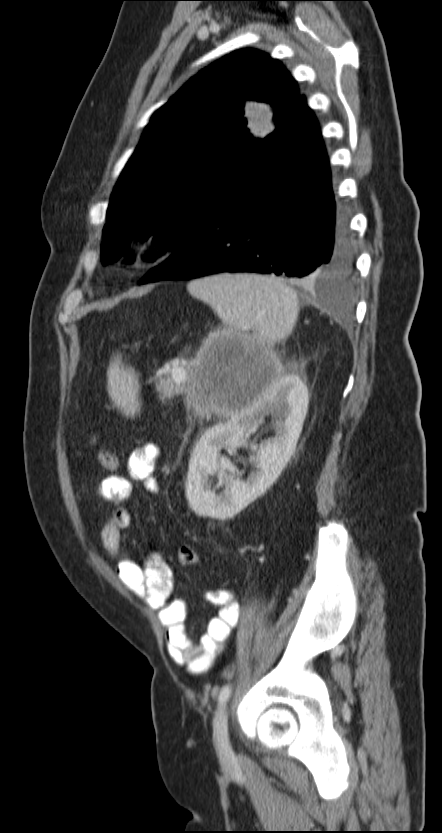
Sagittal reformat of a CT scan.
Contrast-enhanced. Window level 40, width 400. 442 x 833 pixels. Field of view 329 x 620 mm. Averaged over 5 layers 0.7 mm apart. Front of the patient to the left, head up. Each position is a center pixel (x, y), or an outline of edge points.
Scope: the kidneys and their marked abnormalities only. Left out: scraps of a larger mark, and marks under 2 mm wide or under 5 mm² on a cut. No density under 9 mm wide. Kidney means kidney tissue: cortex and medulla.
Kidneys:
Left kidney tissue: outline (284, 375) (296, 375) (300, 379) (303, 379) (307, 384) (308, 392) (310, 395) (310, 400) (308, 402) (307, 415) (303, 423) (302, 431) (300, 433) (295, 454) (291, 458) (291, 460) (275, 483) (262, 496) (254, 500) (251, 504) (249, 504) (232, 520) (213, 520) (207, 517) (197, 515) (190, 508) (186, 495) (186, 481) (189, 470) (189, 463) (197, 443) (210, 427) (213, 427) (217, 424) (227, 423) (231, 420) (232, 417) (239, 417) (245, 409) (262, 396) (274, 379) (279, 379).
[{"finding": "mass next to the left kidney", "size": "72 x 61 mm", "density": "attenuation near 35 HU, hypodense to the adjacent parenchyma (95 HU)", "notes": "more likely arising from the adrenal gland than from the kidney", "location": "outline (223, 330) (235, 331) (246, 335) (256, 344) (271, 351) (277, 357) (279, 363) (273, 376) (273, 379) (262, 397) (247, 406) (240, 409) (235, 409) (228, 415) (206, 416) (200, 410) (195, 408) (188, 396) (193, 370) (193, 363) (204, 340) (212, 333)"}]